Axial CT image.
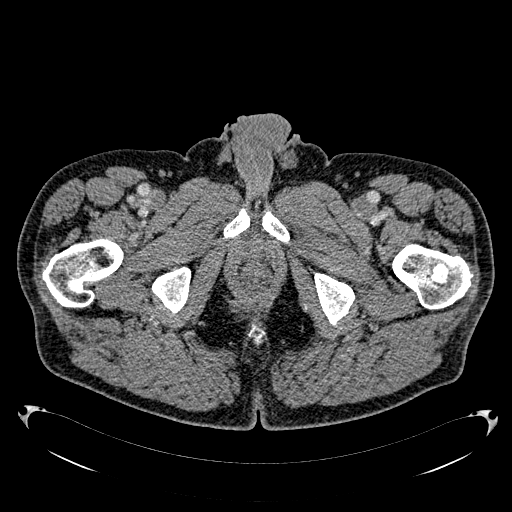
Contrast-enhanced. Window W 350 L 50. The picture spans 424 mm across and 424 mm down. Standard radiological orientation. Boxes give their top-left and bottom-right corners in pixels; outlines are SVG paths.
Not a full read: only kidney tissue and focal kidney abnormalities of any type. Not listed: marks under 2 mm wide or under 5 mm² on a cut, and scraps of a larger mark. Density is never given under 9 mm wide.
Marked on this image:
This slice is roughly 22 cm below the level of the kidney and shows no kidney.